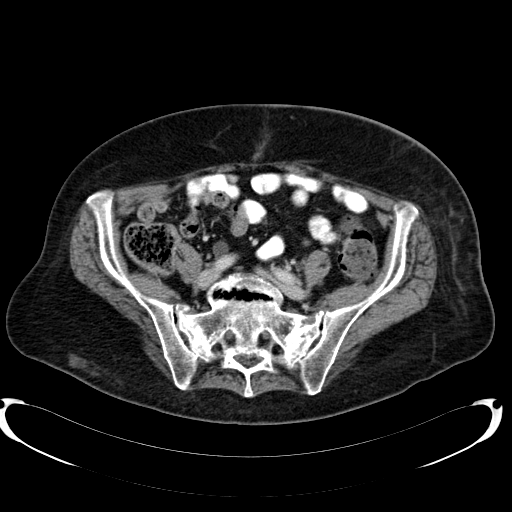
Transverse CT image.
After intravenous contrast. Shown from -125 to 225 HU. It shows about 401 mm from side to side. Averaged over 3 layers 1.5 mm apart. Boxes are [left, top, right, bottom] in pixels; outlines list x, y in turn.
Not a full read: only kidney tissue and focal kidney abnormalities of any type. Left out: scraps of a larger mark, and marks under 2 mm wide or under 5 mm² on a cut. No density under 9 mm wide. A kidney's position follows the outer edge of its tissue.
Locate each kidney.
This slice is about 5 cm below the level of the kidneys and shows no kidney.
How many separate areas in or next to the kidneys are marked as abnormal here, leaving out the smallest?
None.